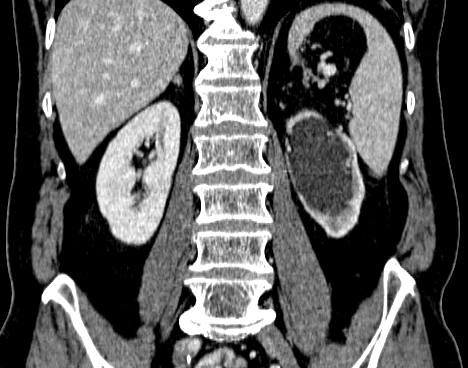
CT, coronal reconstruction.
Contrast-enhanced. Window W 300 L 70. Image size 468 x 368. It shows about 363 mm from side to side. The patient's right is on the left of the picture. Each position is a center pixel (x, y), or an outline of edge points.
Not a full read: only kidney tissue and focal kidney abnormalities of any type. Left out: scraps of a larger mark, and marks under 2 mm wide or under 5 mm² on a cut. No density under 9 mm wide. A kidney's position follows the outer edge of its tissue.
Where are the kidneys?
Right kidney tissue: outline (160, 101) (170, 101) (175, 106) (180, 117) (179, 157) (172, 173) (170, 188) (166, 198) (165, 207) (152, 236) (141, 244) (133, 244) (131, 242) (127, 242) (122, 238) (118, 238) (112, 232) (111, 224) (105, 218) (103, 212) (98, 205) (96, 178) (98, 175) (98, 168) (109, 144) (132, 118) (136, 116) (139, 112). Left kidney tissue: in two parts, outline (303, 110) (311, 110) (313, 112) (316, 112) (321, 118) (306, 118) (304, 120) (298, 122) (293, 127) (292, 130) (287, 130) (286, 129) (287, 118) (290, 116) (293, 116) (297, 112) (301, 112) and outline (341, 132) (349, 137) (355, 149) (356, 158) (363, 178) (365, 193) (356, 224) (345, 236) (341, 238) (334, 238) (332, 236) (329, 236) (325, 232) (325, 230) (313, 219) (306, 208) (304, 207) (303, 203) (300, 201) (300, 197) (304, 196) (318, 211) (329, 213) (331, 217) (333, 217) (344, 206) (351, 189) (351, 177) (350, 169) (347, 162) (349, 156) (345, 144) (339, 137).
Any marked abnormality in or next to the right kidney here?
No. No lesion is recorded in the right kidney on this cut.
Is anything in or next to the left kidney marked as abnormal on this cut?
No. The left kidney shows no marked lesion here.